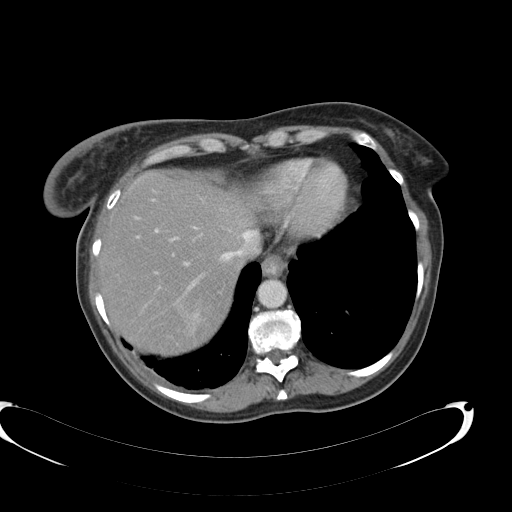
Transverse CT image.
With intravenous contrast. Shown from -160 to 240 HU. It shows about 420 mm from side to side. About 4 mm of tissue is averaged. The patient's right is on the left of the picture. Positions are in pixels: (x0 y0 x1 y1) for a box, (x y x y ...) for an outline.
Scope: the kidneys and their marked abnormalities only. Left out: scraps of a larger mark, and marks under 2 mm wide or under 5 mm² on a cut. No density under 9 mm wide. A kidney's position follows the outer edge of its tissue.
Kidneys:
This slice is about 4 cm above the level of the kidneys and shows no kidney.